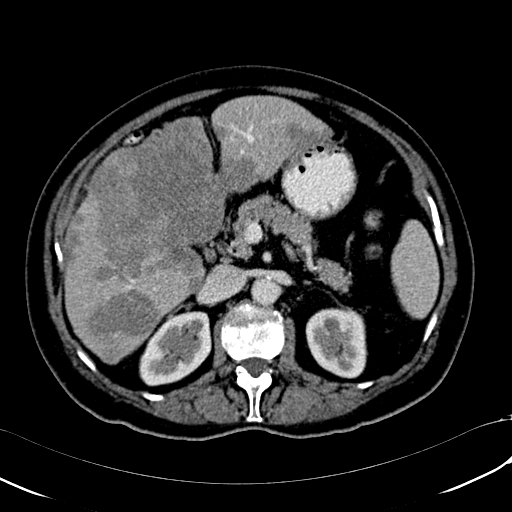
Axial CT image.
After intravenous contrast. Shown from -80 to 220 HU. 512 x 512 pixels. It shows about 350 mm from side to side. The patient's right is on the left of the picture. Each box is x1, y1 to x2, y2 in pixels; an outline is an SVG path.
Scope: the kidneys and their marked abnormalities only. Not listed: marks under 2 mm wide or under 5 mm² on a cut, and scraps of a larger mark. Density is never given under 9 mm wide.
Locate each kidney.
Right kidney tissue: outline M189 312H202L208 318L210 322V333L212 340L211 352L204 361L191 374L186 377L170 384H162L155 387L148 386L143 382L139 373L140 361L148 341L171 317Z, at the level of its upper third. Left kidney tissue: outline M328 309H339L357 314L361 317L363 322L367 345V358L363 371L356 378L340 377L338 374L333 373L322 367L315 361L311 355L310 348L308 346L306 324L316 314Z; the slice crosses its upper third.
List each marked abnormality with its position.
No focal abnormality is marked in either kidney on this image.